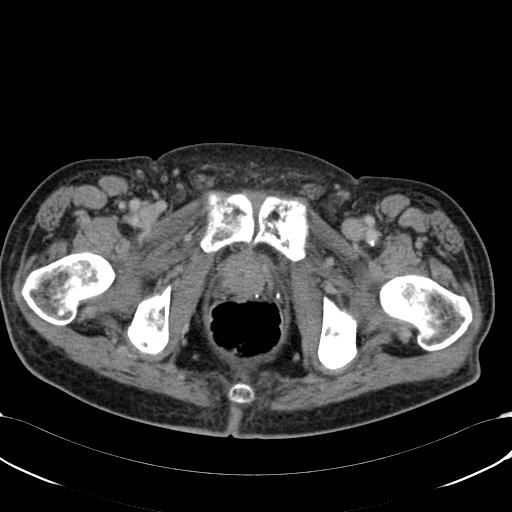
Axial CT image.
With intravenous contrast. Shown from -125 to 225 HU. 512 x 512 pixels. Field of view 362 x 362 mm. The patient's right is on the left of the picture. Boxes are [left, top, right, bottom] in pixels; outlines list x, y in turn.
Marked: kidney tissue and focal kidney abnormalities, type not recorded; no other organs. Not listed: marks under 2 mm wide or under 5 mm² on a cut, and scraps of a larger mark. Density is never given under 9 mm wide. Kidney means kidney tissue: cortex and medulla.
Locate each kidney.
The slice lies below the level of the kidneys, by roughly 18 cm; no kidney tissue is cut.
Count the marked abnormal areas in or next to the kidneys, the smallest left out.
None.